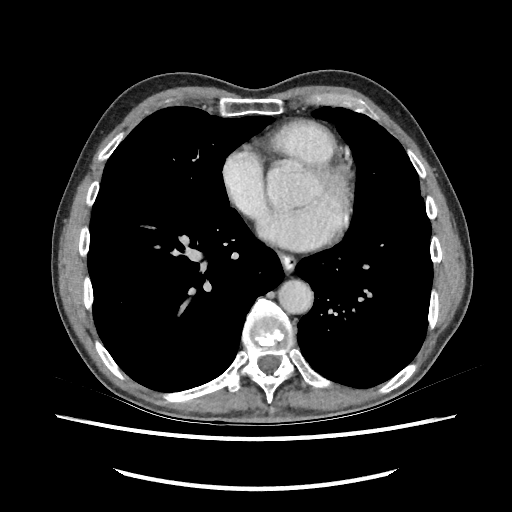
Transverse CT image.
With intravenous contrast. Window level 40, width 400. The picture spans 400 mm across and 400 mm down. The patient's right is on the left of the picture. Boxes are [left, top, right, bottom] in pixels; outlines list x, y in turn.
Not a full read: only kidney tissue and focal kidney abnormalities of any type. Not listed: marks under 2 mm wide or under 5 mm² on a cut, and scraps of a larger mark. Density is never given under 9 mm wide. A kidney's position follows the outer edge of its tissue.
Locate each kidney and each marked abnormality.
No kidney is on this slice, which lies roughly 8 cm above the level of the kidneys.